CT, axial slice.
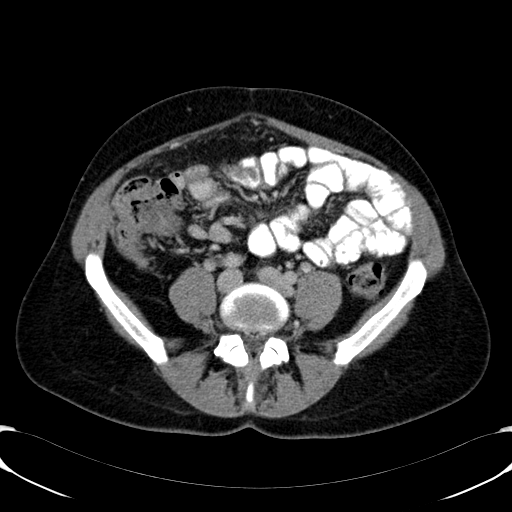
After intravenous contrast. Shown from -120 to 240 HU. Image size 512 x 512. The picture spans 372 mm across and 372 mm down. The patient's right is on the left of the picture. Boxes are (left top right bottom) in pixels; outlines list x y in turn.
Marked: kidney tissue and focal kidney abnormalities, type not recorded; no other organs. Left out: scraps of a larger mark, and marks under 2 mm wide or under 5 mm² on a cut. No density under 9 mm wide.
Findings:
This slice is roughly 3 cm below the level of the kidneys and shows no kidney.